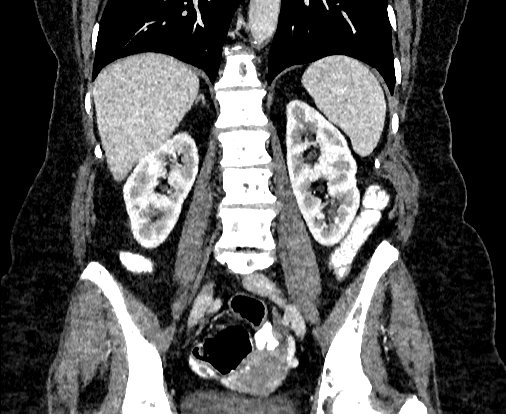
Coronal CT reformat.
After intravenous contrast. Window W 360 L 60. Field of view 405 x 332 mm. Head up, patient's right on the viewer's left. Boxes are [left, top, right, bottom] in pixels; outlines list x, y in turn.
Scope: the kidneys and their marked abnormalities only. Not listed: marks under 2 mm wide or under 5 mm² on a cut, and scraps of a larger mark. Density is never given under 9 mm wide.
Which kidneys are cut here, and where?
Right kidney [121, 131, 201, 251]. The left renal parenchyma is at [284, 98, 362, 248].
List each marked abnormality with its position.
6 x 5 mm lesion of the right kidney, lateral lower third, at [125, 219, 132, 228].
The left kidney shows no marked lesion here.